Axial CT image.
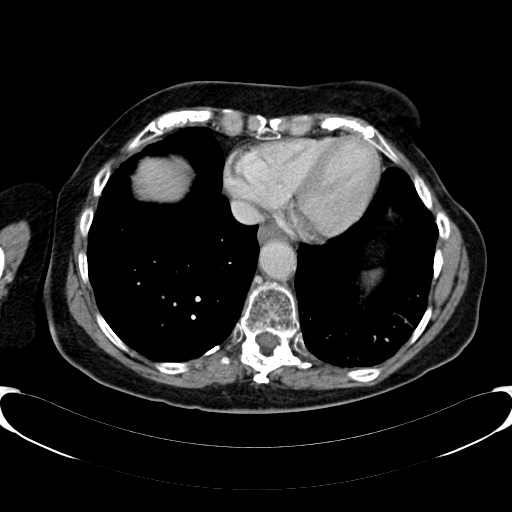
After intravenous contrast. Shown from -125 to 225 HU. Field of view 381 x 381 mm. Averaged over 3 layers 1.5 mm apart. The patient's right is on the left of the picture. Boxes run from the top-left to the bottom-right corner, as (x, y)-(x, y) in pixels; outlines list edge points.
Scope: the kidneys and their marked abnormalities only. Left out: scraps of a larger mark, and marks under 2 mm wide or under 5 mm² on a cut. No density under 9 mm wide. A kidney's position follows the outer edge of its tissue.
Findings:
No kidney is on this slice, which lies roughly 3 cm above the level of the kidneys.